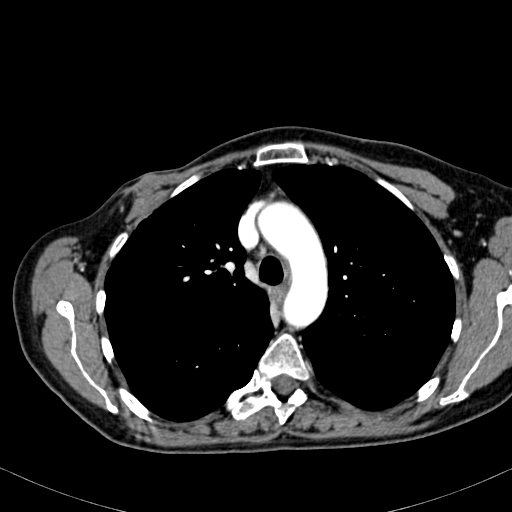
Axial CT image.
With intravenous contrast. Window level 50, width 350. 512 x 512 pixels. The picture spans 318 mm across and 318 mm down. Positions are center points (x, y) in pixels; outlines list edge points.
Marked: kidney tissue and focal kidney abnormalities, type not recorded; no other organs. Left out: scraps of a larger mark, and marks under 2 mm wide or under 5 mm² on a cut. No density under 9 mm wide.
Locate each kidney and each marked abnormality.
This slice is roughly 18 cm above the level of the kidneys and shows no kidney.